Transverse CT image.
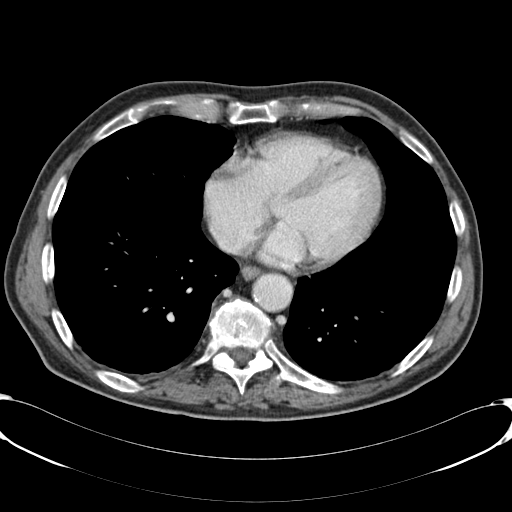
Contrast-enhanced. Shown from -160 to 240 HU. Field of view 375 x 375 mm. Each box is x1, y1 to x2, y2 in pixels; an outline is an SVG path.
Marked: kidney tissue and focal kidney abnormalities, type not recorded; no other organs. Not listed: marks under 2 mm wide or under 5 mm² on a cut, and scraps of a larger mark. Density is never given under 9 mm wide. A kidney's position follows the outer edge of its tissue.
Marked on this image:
The slice lies above the level of the kidneys, by roughly 9 cm; no kidney tissue is cut.